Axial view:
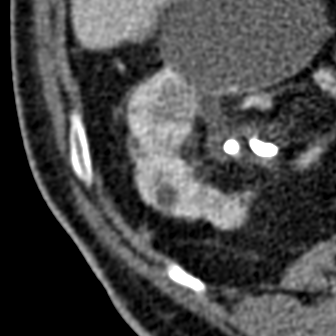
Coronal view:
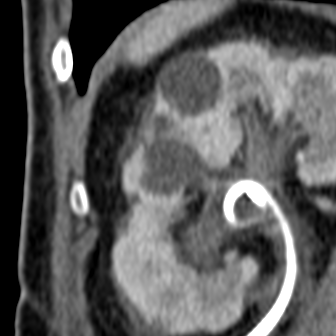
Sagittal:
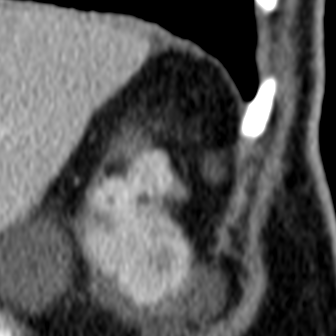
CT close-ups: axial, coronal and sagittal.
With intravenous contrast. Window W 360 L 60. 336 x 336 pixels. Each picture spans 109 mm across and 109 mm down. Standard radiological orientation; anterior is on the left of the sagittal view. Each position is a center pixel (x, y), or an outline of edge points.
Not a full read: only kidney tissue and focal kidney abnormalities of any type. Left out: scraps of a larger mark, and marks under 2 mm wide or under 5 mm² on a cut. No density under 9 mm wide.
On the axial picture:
Right kidney tissue: outline (164, 64) (183, 80) (195, 86) (200, 86) (210, 91) (218, 91) (223, 94) (222, 99) (212, 99) (201, 110) (197, 119) (197, 128) (184, 146) (184, 160) (187, 164) (187, 169) (197, 181) (202, 181) (209, 186) (214, 186) (237, 198) (237, 205) (242, 208) (242, 220) (233, 229) (218, 229) (209, 221) (188, 221) (175, 213) (170, 213) (169, 208) (179, 200) (179, 194) (170, 186) (159, 184) (155, 188) (158, 194) (158, 203) (156, 205) (151, 205) (142, 196) (139, 190) (139, 180) (131, 167) (129, 149) (131, 148) (140, 152) (144, 148) (144, 143) (137, 136) (129, 136) (129, 94) (132, 89) (136, 93) (150, 78) (158, 75).
Abnormality of the right kidney, lateral part, 6 by 5 mm, at center (136, 144).
Abnormality of the right kidney, at center (167, 197); only its edge is cut here.
Right renal abnormality, outline (167, 0) (324, 0) (327, 4) (327, 24) (322, 40) (314, 56) (309, 63) (295, 75) (270, 86) (256, 88) (252, 91) (236, 91) (232, 94) (221, 94) (217, 91) (209, 91) (205, 88) (194, 86) (182, 80) (163, 61) (163, 48) (158, 43) (158, 15); partly outside the picture.
Abnormality of the right kidney, at center (242, 202); under 5 mm on this cut.
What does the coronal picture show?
Right kidney tissue: in two parts, outline (137, 121) (145, 122) (152, 133) (151, 139) (145, 146) (145, 174) (148, 192) (151, 195) (175, 195) (182, 187) (187, 187) (187, 197) (172, 224) (171, 231) (177, 257) (181, 263) (185, 267) (192, 269) (217, 269) (223, 263) (224, 256) (228, 251) (239, 251) (249, 256) (258, 265) (257, 276) (245, 300) (242, 318) (213, 333) (168, 335) (168, 332) (163, 325) (151, 323) (130, 305) (123, 292) (119, 290) (114, 282) (116, 277) (111, 266) (111, 252) (115, 235) (128, 212) (129, 206) (144, 202) (141, 192) (133, 191) (127, 194) (123, 189) (124, 169) (134, 146) (136, 136) (135, 123) and outline (238, 39) (269, 39) (276, 43) (282, 43) (297, 52) (335, 52) (335, 185) (312, 186) (304, 179) (301, 171) (301, 150) (308, 137) (306, 133) (296, 122) (290, 119) (278, 121) (272, 117) (266, 96) (263, 96) (253, 103) (244, 104) (227, 115) (232, 123) (239, 129) (239, 140) (235, 146) (234, 152) (227, 161) (228, 166) (214, 173) (209, 173) (210, 166) (200, 157) (194, 140) (190, 136) (177, 134) (176, 124) (170, 118) (158, 112) (155, 104) (146, 102) (151, 94) (160, 91) (168, 104) (169, 110) (180, 117) (194, 116) (202, 112) (207, 112) (215, 107) (221, 99) (224, 87) (217, 64) (207, 55) (208, 49) (215, 43) (231, 43) (cut off by the picture's edge).
Abnormality of the right kidney, outline (124, 302) (128, 302) (131, 305) (136, 307) (142, 315) (149, 318) (152, 317) (153, 319) (151, 320) (151, 321) (153, 323) (159, 323) (165, 325) (168, 330) (168, 335) (167, 335) (132, 335) (131, 332) (132, 326) (122, 304); partly outside the picture.
The right kidney has an abnormality of 6 by 5 mm, lateral part, at center (136, 198).
Abnormality of the right kidney, lateral part, 32 by 23 mm, outline (142, 103) (156, 104) (159, 112) (171, 118) (176, 123) (178, 134) (191, 136) (195, 141) (200, 156) (210, 165) (207, 176) (183, 187) (176, 195) (150, 195) (148, 193) (145, 175) (145, 145) (152, 134) (139, 116) (138, 108).
Abnormality of the right kidney, 24 by 22 mm, at center (190, 82).
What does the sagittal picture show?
Right kidney tissue: outline (130, 123) (143, 123) (140, 129) (142, 137) (155, 145) (165, 156) (165, 160) (176, 179) (176, 189) (169, 207) (184, 228) (192, 248) (192, 256) (202, 269) (200, 273) (193, 274) (174, 296) (166, 300) (171, 306) (171, 310) (167, 311) (136, 308) (126, 305) (127, 300) (120, 295) (121, 276) (118, 273) (106, 269) (101, 261) (93, 259) (90, 245) (83, 237) (82, 215) (93, 191) (100, 181) (114, 175) (120, 169) (122, 147) (118, 142) (125, 137) (126, 127).
Abnormality of the right kidney, at center (37, 263); partly outside the picture.
Right renal abnormality, outline (80, 242) (90, 243) (94, 258) (103, 261) (108, 269) (122, 276) (120, 291) (127, 299) (126, 303) (130, 306) (169, 310) (172, 308) (167, 304) (166, 298) (173, 296) (190, 275) (204, 274) (211, 271) (217, 271) (223, 276) (225, 304) (217, 314) (209, 318) (211, 327) (206, 333) (198, 333) (191, 335) (139, 335) (138, 327) (136, 325) (121, 322) (114, 312) (110, 311) (87, 291) (91, 262) (81, 251); cut off by the picture's edge.
5 by 5 mm abnormality of the right kidney, at center (143, 198).
Right renal abnormality, at center (212, 164); only its edge is cut here.
Axial center (136, 144), coronal center (136, 198) and sagittal center (143, 198) show the same abnormality: right kidney, 5 x 5 x 5 mm (transverse x AP x craniocaudal).